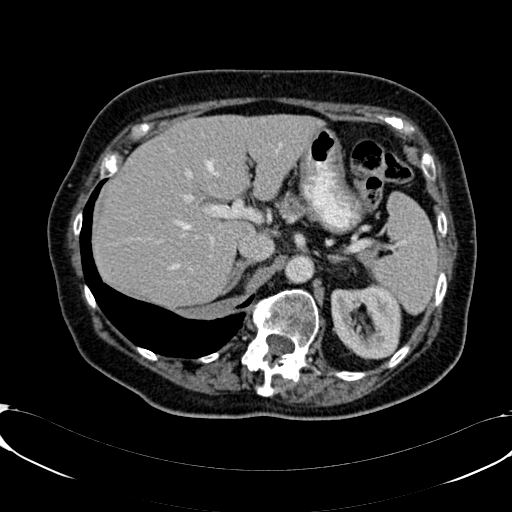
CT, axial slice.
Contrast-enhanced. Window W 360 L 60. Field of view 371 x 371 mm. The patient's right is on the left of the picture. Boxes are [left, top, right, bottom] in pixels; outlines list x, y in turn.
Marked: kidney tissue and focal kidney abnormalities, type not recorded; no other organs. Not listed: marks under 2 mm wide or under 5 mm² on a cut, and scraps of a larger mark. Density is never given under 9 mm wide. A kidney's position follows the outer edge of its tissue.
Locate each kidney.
The right kidney is not seen on this cut. The left renal parenchyma is at [329, 283, 403, 361].
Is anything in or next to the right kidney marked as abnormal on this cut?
No.
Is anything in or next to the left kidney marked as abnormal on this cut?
None to list on this cut.